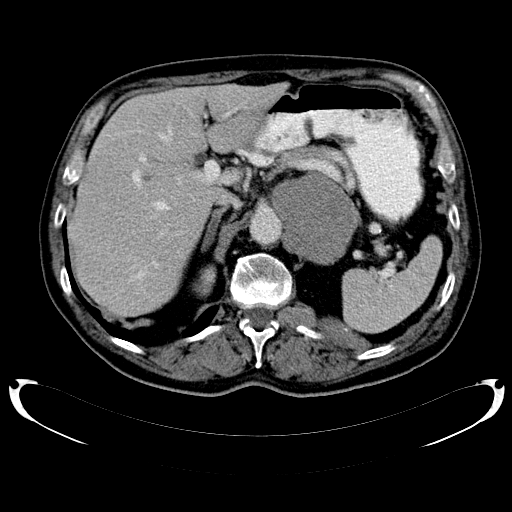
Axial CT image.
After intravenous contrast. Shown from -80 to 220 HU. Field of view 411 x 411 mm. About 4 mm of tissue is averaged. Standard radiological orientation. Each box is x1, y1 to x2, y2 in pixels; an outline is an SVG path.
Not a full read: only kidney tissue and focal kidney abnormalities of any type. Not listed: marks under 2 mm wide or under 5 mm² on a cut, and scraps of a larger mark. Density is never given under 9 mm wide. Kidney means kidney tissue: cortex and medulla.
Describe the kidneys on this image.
Right kidney tissue: x1=198 y1=265 x2=217 y2=295. The left kidney is not seen on this cut.
The right kidney shows no marked focal abnormality here.